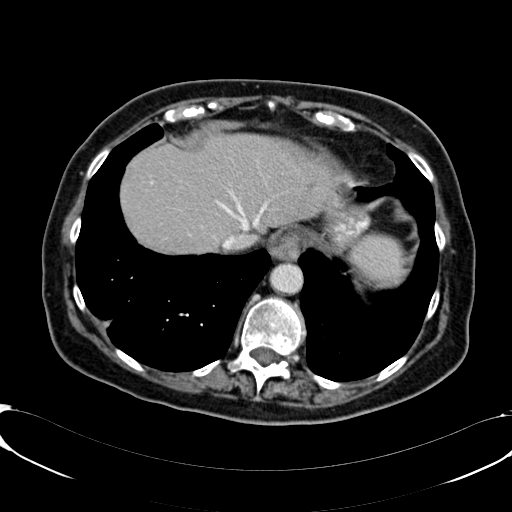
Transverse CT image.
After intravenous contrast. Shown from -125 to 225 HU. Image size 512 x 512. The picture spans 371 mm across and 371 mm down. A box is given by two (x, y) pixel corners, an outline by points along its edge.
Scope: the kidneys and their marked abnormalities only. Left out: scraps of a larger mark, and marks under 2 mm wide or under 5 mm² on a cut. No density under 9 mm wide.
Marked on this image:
No kidney is on this slice, which lies less than 3 cm above the level of the kidneys.